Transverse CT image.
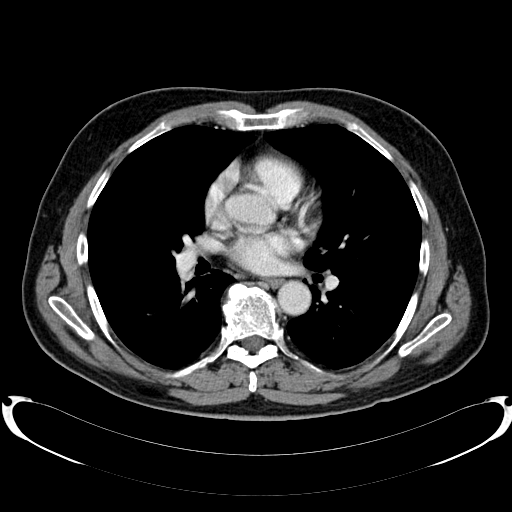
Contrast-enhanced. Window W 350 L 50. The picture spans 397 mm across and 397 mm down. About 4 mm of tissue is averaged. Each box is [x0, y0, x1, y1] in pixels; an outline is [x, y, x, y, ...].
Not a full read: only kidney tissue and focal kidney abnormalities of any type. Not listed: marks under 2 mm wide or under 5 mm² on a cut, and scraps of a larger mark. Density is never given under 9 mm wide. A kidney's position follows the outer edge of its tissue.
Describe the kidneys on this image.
No kidney is on this slice, which lies about 14 cm above the level of the kidneys.